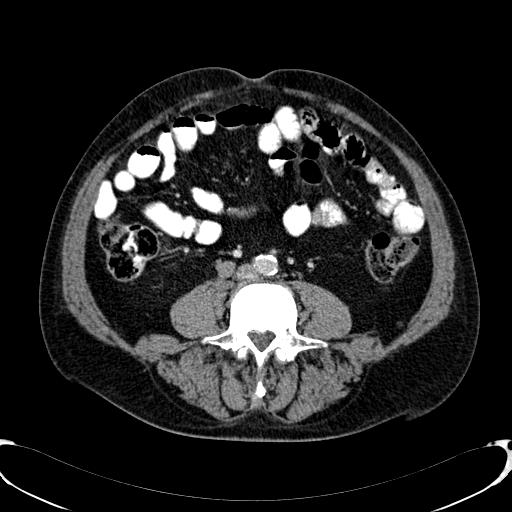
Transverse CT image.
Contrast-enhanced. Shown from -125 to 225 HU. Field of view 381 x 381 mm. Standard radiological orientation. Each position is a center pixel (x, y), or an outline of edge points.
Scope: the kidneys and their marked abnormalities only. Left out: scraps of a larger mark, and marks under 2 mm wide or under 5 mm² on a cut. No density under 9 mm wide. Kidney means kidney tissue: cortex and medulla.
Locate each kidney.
No kidney is on this slice, which lies less than 3 cm below the level of the kidneys.
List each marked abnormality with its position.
None.